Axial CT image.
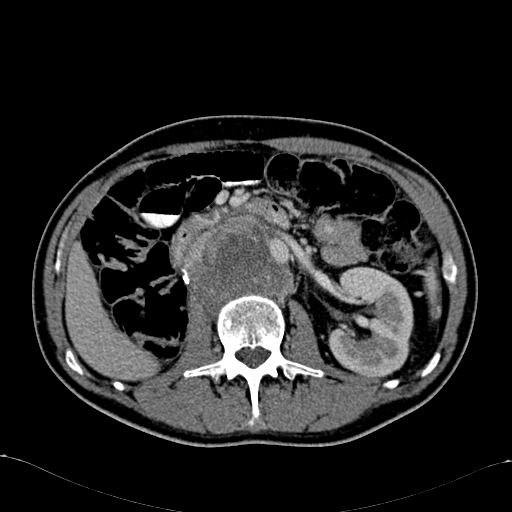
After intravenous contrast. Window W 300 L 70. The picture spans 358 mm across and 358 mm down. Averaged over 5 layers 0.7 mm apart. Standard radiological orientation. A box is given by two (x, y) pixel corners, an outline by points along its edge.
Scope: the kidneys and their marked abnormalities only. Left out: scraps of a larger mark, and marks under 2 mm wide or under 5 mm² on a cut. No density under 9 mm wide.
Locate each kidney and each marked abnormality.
There is no right kidney. Left kidney tissue: (327, 265)-(415, 380), at the level of its mid portion.
No abnormality is recorded in the left kidney on this cut.